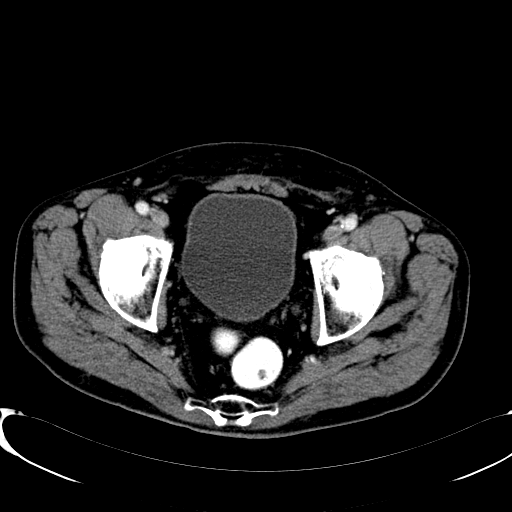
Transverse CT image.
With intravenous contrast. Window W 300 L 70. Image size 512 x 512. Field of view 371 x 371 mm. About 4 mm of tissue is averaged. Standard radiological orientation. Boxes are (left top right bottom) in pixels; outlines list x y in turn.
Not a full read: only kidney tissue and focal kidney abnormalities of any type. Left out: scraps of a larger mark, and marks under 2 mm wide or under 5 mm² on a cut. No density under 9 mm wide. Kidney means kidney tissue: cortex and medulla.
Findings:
This slice is about 16 cm below the level of the kidneys and shows no kidney.